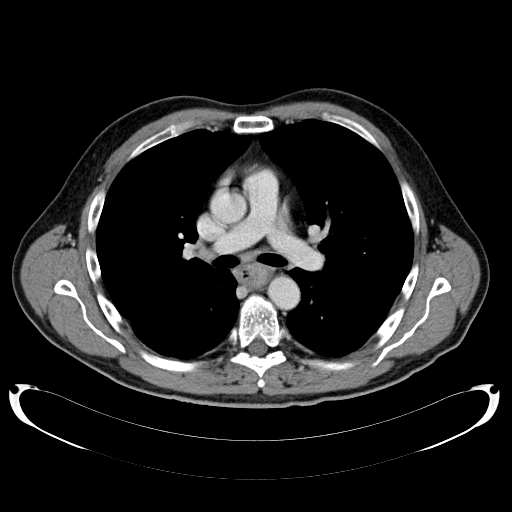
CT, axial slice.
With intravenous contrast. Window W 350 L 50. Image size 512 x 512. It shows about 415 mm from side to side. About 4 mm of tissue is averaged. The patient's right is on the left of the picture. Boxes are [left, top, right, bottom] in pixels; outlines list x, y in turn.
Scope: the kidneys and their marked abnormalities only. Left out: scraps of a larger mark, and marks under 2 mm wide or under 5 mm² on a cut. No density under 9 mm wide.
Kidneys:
The slice lies above the level of the kidneys, by about 15 cm; no kidney tissue is cut.